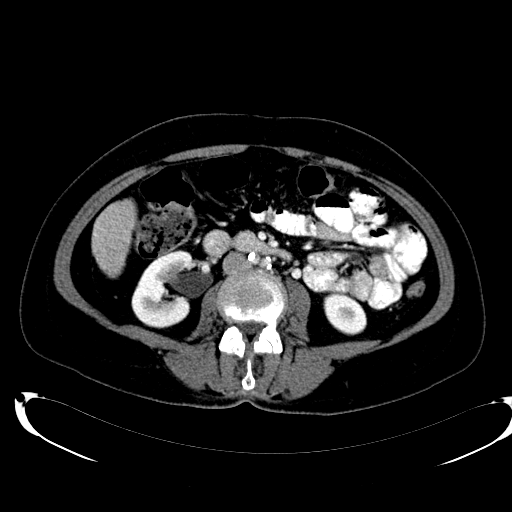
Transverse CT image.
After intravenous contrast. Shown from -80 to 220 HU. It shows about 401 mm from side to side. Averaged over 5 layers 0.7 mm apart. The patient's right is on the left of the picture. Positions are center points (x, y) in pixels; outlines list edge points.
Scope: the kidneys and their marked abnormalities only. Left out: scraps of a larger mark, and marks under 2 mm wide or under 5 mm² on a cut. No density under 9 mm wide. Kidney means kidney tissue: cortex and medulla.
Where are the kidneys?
Right kidney tissue: outline (177, 251) (188, 252) (188, 254) (191, 256) (191, 265) (174, 272) (170, 276) (168, 281) (162, 286) (161, 293) (163, 298) (169, 304) (177, 300) (187, 302) (188, 315) (182, 321) (173, 326) (155, 327) (148, 325) (144, 323) (141, 318) (134, 313) (132, 307) (133, 295) (136, 291) (138, 283) (147, 268) (152, 263) (159, 260) (162, 257) (168, 256) (170, 253) (174, 253); the slice crosses its interpolar region. Left kidney tissue: outline (331, 296) (344, 296) (356, 301) (361, 307) (366, 317) (365, 327) (359, 332) (347, 333) (341, 331) (334, 324) (331, 323) (328, 320) (325, 307) (325, 301); the slice crosses its lower pole.
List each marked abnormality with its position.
No focal abnormality is marked in either kidney on this image.